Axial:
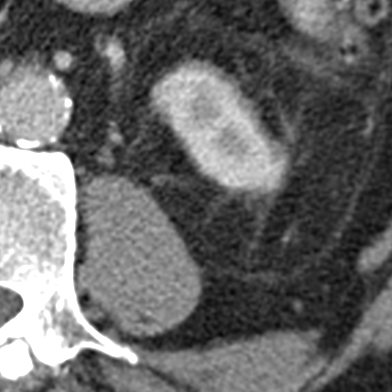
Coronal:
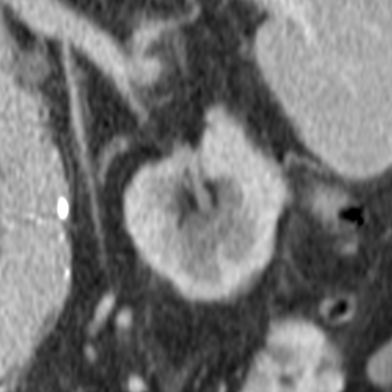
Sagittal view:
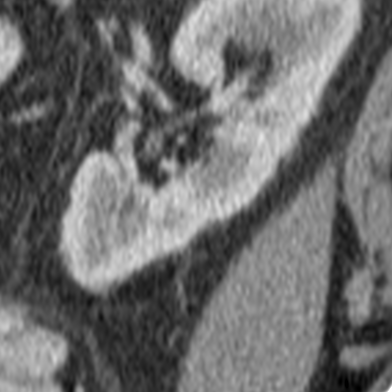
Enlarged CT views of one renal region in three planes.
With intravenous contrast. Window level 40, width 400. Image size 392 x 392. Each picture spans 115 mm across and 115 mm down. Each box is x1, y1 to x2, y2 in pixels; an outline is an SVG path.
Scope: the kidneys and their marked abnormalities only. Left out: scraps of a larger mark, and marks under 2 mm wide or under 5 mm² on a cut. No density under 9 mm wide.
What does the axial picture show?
Left kidney tissue: x1=150 y1=58 x2=290 y2=198; the slice crosses its lower third.
No lesion is recorded in the left kidney on this cut.
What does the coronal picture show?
Left kidney x1=120 y1=106 x2=291 y2=309.
No lesion is recorded in the left kidney on this cut.
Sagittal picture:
Left kidney tissue: x1=56 y1=0 x2=366 y2=299 (partly outside the picture).
No lesion is recorded in the left kidney on this cut.